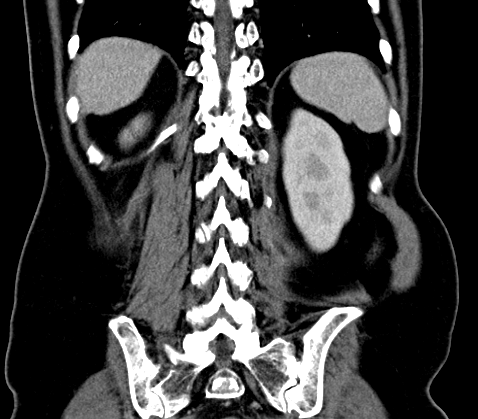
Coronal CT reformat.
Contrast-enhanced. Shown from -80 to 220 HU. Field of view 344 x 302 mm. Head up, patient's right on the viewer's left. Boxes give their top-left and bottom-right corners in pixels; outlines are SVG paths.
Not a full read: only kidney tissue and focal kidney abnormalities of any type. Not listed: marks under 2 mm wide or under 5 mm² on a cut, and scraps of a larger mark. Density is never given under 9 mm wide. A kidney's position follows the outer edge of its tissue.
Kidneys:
Right kidney x1=118 y1=115 x2=150 y2=150. Left kidney x1=280 y1=107 x2=356 y2=253.
No focal abnormality is marked in either kidney on this image.